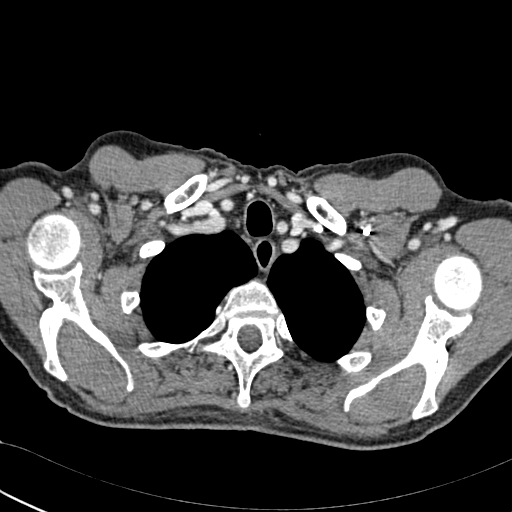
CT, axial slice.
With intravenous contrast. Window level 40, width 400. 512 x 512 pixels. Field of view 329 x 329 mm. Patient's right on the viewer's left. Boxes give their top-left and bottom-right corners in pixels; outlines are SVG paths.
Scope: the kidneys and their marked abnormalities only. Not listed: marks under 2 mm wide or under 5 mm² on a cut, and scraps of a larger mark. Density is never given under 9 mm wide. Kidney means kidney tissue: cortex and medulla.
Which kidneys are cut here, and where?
No kidney is on this slice, which lies about 25 cm above the level of the kidney.
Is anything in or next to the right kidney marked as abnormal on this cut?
No.
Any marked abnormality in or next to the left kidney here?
No.